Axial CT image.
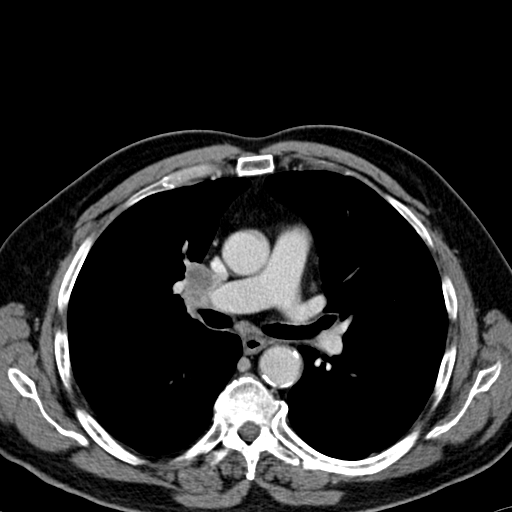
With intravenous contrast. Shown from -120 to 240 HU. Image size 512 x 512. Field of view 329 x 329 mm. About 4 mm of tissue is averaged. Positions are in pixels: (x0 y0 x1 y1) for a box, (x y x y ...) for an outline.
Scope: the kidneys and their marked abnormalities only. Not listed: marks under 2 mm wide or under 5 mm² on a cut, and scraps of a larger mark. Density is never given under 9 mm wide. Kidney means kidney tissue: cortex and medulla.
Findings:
This slice is roughly 12 cm above the level of the kidneys and shows no kidney.